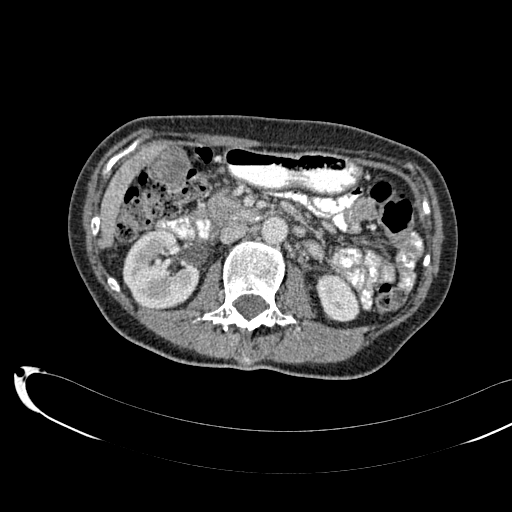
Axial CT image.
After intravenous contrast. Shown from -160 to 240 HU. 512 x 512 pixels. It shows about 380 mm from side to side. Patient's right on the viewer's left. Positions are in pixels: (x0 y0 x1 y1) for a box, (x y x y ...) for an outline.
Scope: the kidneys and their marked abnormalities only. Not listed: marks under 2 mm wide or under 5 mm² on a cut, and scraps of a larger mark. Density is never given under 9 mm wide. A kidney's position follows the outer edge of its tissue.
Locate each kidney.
Right kidney tissue: outline (156 230 166 230 167 232 170 232 170 234 173 235 175 238 175 242 173 242 173 245 171 240 168 247 165 248 162 253 156 256 155 259 152 261 153 264 159 263 161 267 166 268 167 274 169 276 173 274 175 271 180 271 186 266 186 264 194 265 198 268 199 271 197 286 195 287 194 291 191 293 189 298 185 302 180 303 179 305 167 307 166 309 150 309 149 307 141 306 137 302 131 289 127 286 124 280 124 265 129 251 141 237 145 236 148 233 155 232), cut through its mid portion. Left kidney tissue: outline (326 275 338 276 339 278 344 280 348 284 350 290 356 296 358 308 360 309 358 311 357 317 352 321 335 321 334 319 331 319 323 309 321 299 319 298 318 294 318 282 322 276); the slice crosses its lower pole.
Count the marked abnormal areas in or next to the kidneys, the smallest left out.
None.
No focal abnormality is marked in either kidney on this image.